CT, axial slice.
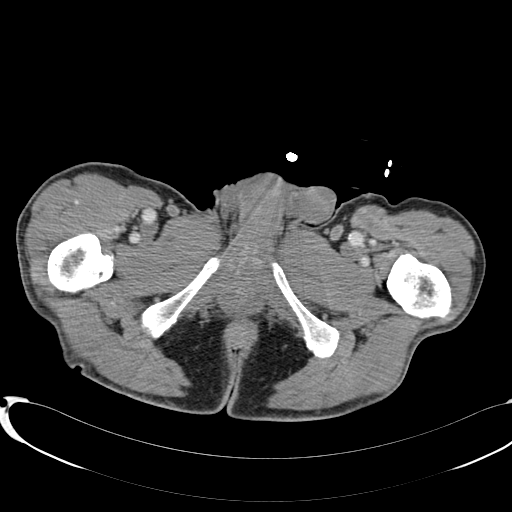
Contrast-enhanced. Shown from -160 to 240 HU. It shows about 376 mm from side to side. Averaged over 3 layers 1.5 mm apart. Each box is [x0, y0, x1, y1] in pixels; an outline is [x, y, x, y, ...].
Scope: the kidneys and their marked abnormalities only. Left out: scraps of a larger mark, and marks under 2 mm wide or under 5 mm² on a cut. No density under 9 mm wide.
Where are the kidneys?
This slice is roughly 24 cm below the level of the kidneys and shows no kidney.
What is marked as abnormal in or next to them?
None.